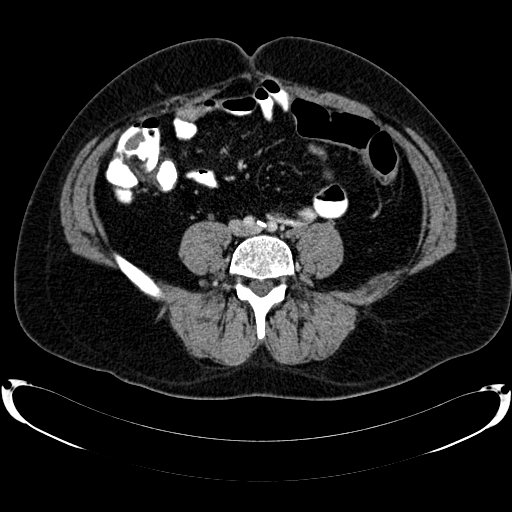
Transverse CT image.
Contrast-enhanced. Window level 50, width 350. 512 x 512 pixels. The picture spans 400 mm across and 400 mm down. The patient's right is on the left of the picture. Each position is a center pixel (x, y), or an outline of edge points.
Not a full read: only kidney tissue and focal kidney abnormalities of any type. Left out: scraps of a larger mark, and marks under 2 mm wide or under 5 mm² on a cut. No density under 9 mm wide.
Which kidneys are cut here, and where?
This slice is roughly 4 cm below the level of the kidneys and shows no kidney.
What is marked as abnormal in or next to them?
None.